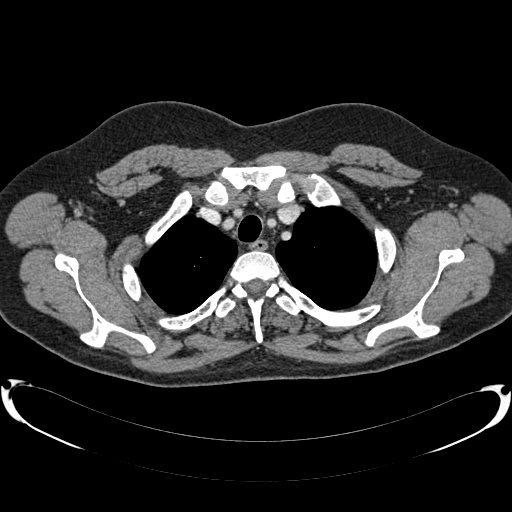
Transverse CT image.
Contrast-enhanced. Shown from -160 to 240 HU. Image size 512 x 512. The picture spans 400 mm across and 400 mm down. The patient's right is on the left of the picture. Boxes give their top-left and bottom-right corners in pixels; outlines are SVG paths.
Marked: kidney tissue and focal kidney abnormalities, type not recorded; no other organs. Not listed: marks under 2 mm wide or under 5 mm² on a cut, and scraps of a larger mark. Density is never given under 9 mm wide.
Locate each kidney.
No kidney is on this slice, which lies roughly 25 cm above the level of the kidneys.
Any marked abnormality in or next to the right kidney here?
No.
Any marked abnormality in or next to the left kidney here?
No.